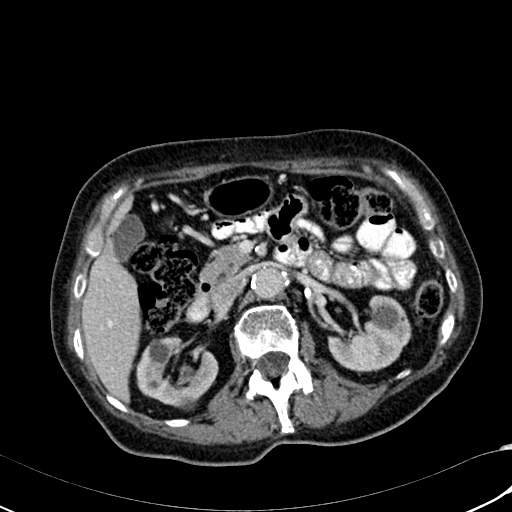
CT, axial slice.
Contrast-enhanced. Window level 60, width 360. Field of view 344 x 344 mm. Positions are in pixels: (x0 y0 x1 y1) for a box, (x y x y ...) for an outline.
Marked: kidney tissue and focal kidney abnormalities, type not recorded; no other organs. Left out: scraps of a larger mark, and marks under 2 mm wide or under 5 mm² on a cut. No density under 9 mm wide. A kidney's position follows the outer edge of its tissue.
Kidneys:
Right kidney tissue: in two parts, outline (149 347 150 356 152 359 156 362 165 363 163 375 169 379 170 383 175 388 187 388 191 384 193 376 201 365 203 355 205 352 210 352 214 359 216 360 216 362 218 362 219 372 215 377 214 383 201 396 198 402 190 400 183 403 179 408 162 404 163 403 159 400 156 400 147 395 140 388 138 382 139 364 144 352) and (159 336 183 358). Left kidney tissue: outline (380 296 387 297 392 300 402 309 404 316 400 320 402 321 406 320 411 325 411 338 409 338 408 343 403 348 397 359 383 369 380 369 378 371 356 371 348 369 342 366 329 352 328 338 341 338 345 342 352 342 356 336 361 336 366 332 367 330 364 327 366 322 369 322 372 320 380 328 391 330 400 321 398 319 397 312 393 308 384 305 379 306 371 312 369 308 369 302 373 298), at the level of its middle third.
Abnormality of the right kidney, lateral part, 6 mm, at (148 380 159 389). Abnormality of the right kidney, anterolateral part, 16 mm, at (149 338 170 364); attenuation near 5 HU, close to water in density, lower than the kidney tissue beside it (about 105 HU). Right renal abnormality, at (178 399 198 413); seen only at its margin on this cut. The left kidney has an abnormality of 19 mm, anterior part, at (370 304 400 331); about 25 HU inside, lower than the kidney tissue beside it (about 120 HU). Left renal abnormality, at (400 315 407 322); under 5 mm on this cut.